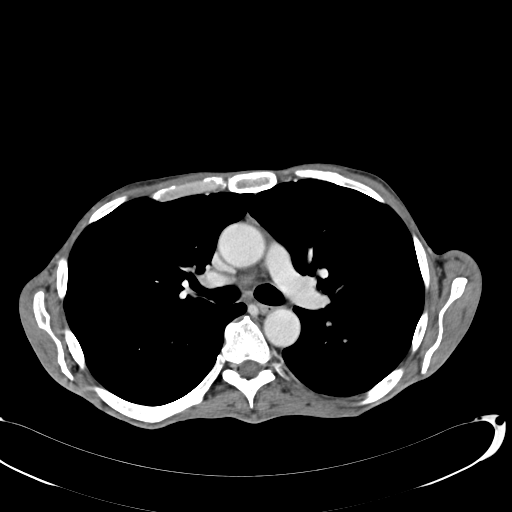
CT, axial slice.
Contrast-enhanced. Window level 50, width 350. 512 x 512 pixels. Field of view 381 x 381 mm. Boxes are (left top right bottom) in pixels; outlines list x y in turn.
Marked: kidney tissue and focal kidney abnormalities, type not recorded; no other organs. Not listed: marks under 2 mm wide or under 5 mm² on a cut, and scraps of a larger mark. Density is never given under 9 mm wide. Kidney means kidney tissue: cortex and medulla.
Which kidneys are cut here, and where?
No kidney is on this slice, which lies roughly 21 cm above the level of the kidney.
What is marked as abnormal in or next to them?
None.